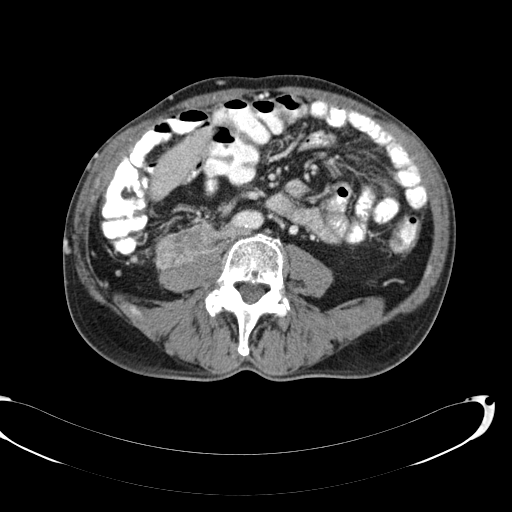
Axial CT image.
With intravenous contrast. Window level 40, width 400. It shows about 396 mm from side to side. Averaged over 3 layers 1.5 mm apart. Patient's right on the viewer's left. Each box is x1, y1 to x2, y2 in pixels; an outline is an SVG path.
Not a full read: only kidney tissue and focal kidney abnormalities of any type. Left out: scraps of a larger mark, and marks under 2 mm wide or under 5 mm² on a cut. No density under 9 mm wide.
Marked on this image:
This slice is less than 3 cm below the level of the kidney and shows no kidney.